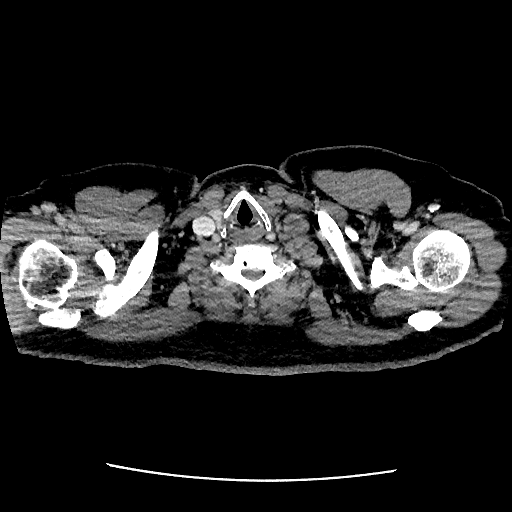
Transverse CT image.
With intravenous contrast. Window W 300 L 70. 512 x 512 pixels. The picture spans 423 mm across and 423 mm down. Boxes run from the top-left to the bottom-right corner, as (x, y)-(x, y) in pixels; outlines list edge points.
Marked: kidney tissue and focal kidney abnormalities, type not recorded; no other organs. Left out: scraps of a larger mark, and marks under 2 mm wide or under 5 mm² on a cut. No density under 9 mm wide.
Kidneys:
No kidney is on this slice, which lies about 29 cm above the level of the kidneys.